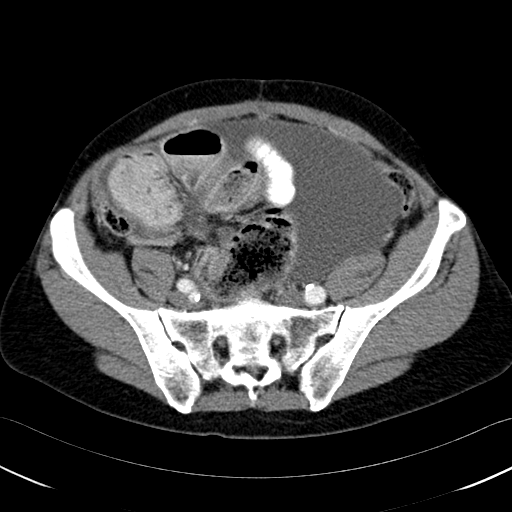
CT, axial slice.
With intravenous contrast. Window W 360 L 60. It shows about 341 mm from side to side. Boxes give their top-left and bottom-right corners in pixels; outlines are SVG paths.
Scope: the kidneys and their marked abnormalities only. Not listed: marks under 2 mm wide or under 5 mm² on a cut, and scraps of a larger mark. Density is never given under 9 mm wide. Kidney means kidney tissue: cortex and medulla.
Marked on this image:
No kidney is on this slice, which lies roughly 9 cm below the level of the kidneys.